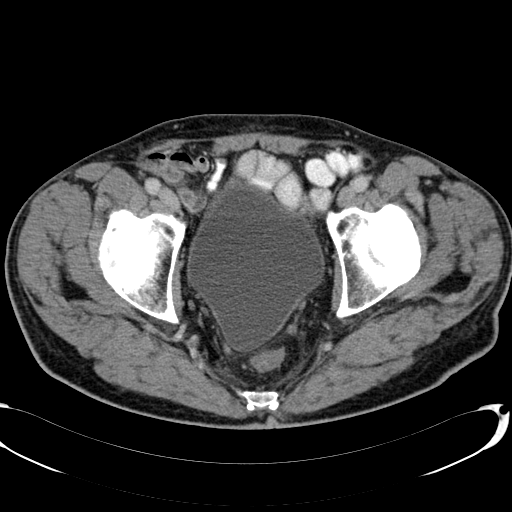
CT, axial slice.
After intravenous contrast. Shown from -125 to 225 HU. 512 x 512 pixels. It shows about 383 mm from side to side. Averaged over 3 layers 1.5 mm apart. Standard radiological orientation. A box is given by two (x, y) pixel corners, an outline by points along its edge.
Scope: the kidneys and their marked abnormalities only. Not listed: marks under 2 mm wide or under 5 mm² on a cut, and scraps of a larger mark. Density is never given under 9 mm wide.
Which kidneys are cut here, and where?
This slice is roughly 9 cm below the level of the kidneys and shows no kidney.
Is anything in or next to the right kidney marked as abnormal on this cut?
No.
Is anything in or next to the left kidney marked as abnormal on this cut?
No.